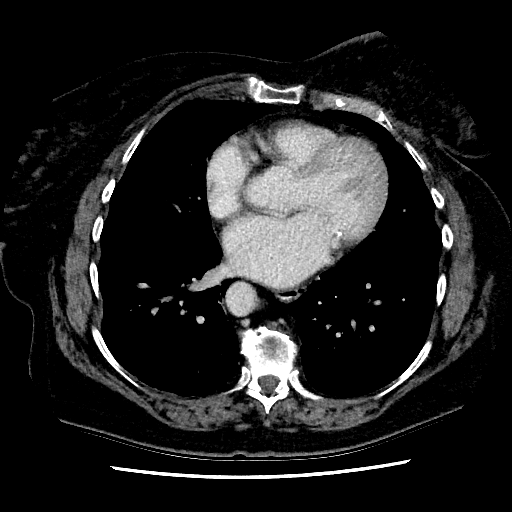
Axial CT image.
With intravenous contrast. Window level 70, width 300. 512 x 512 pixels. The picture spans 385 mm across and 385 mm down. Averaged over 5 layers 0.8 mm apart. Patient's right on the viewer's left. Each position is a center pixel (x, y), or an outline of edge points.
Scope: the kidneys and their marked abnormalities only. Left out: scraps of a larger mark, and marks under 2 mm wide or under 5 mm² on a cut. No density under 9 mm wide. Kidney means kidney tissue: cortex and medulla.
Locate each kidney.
This slice is about 4 cm above the level of the kidneys and shows no kidney.
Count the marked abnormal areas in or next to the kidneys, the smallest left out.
None.